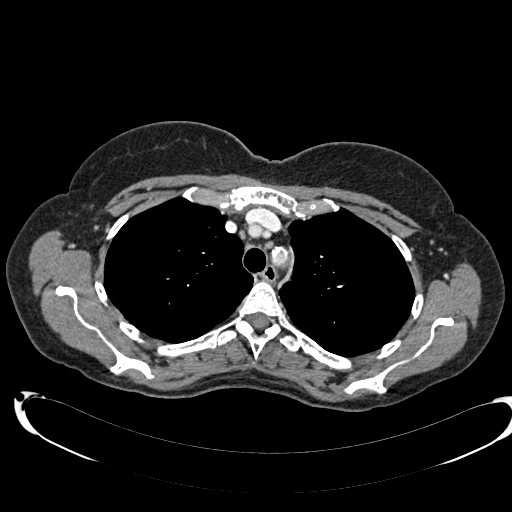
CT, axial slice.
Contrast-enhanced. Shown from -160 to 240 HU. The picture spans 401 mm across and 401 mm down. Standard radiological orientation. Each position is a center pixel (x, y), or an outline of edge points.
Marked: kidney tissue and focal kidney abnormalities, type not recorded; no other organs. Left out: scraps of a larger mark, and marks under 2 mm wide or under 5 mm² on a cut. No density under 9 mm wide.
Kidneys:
This slice is roughly 22 cm above the level of the kidneys and shows no kidney.